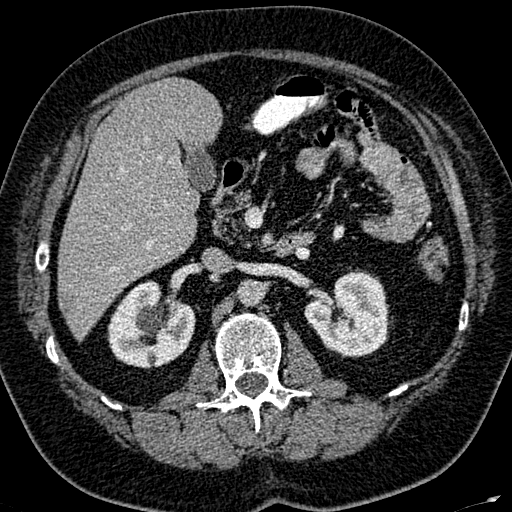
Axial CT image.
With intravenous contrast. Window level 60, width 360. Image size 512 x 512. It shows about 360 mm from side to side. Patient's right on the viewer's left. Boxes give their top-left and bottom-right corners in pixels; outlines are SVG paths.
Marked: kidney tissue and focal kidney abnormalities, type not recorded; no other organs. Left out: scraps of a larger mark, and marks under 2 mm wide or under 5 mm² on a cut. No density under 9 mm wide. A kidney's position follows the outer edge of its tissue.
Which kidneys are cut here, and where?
Right kidney tissue: outline M150 282L158 284L159 297L158 302L155 306L143 310L139 316L138 327L144 334L141 335L139 339L147 346H153L157 343L162 331L168 328L169 320L171 319L176 304L178 303L191 307L195 314V330L193 331L191 341L189 342L188 346L174 360L169 361L168 363L163 364L162 366H156V361L158 359L157 355L149 354L147 357V361L150 364L149 367L131 366L130 364L119 360L112 351L110 344V323L112 316L117 310L119 303L124 299V297L139 284Z. Left kidney tissue: outline M353 272L370 274L372 277H374L381 283L384 289L385 302L387 303L388 309L387 340L385 341L383 346L379 347L373 353L367 354L366 356H344L343 354L338 353L335 350H331L323 343L319 334L314 330V328L311 326L306 317V307L311 302H323L325 304H330L332 320L346 321L352 327L353 321L351 320V318L337 307L336 283L340 277Z.
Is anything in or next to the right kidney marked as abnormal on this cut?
Yes. The right kidney has an abnormality of 10 by 8 mm, posterior part, at x1=146 y1=353 x2=159 y2=368.
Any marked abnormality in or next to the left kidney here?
No. No abnormality is recorded in the left kidney on this cut.